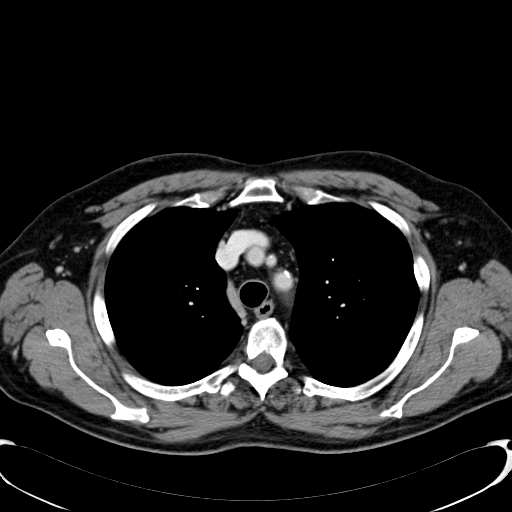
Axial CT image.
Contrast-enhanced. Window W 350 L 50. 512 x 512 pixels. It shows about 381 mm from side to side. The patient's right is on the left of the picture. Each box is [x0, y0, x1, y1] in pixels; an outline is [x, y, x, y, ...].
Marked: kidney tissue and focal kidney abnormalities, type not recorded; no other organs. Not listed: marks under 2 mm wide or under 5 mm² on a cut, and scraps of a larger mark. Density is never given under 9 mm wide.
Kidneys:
The slice lies above the level of the kidneys, by about 23 cm; no kidney tissue is cut.